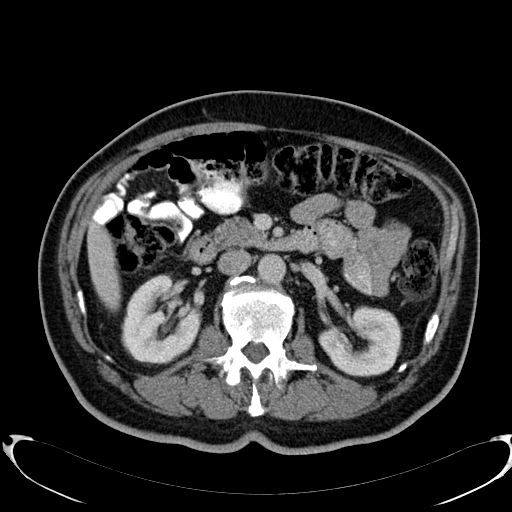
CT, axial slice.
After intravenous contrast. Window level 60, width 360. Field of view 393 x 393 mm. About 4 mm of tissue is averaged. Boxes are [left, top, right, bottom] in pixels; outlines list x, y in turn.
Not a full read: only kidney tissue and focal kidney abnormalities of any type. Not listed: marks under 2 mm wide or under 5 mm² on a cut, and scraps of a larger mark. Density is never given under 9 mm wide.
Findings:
Right kidney [120, 273, 203, 364], at the level of its middle third. Left kidney tissue: [317, 304, 403, 379].
No focal abnormality is marked in either kidney on this image.